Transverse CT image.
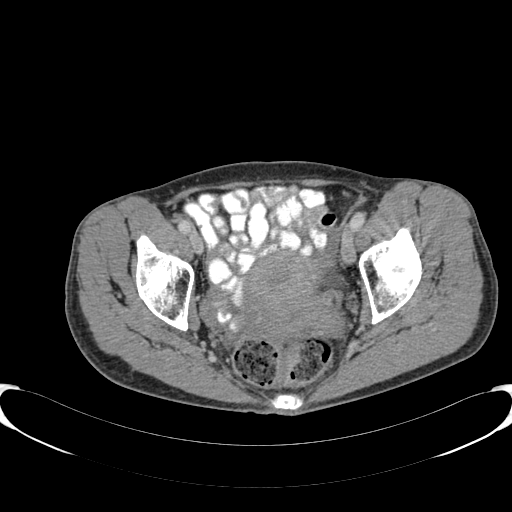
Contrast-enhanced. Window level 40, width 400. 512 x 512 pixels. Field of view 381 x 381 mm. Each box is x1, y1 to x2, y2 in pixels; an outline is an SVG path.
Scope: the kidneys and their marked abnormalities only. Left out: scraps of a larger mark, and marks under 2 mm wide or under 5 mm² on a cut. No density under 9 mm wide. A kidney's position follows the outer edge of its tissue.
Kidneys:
This slice is roughly 11 cm below the level of the kidneys and shows no kidney.